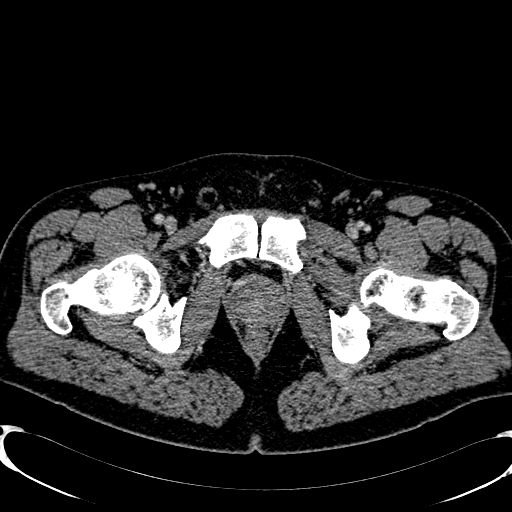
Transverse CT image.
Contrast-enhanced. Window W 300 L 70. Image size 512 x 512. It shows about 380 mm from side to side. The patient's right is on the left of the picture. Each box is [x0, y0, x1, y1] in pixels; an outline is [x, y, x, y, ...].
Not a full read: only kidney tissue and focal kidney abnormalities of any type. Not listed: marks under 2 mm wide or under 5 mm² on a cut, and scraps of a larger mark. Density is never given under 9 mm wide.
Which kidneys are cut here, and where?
This slice is about 24 cm below the level of the kidneys and shows no kidney.
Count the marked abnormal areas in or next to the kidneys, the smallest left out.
None.